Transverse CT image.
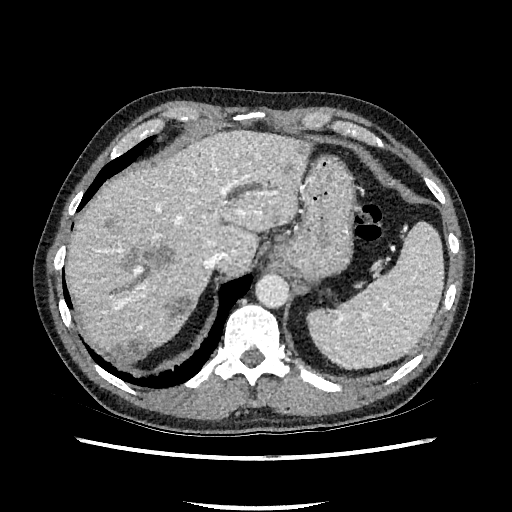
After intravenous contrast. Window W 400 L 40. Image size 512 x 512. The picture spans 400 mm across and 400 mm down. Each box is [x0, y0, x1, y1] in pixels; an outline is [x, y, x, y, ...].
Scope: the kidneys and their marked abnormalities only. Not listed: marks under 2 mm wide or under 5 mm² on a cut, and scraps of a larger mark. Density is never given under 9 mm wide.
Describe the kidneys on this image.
No kidney is on this slice, which lies about 3 cm above the level of the kidneys.